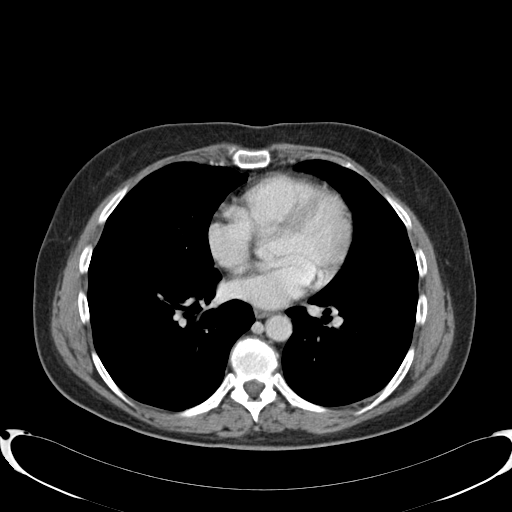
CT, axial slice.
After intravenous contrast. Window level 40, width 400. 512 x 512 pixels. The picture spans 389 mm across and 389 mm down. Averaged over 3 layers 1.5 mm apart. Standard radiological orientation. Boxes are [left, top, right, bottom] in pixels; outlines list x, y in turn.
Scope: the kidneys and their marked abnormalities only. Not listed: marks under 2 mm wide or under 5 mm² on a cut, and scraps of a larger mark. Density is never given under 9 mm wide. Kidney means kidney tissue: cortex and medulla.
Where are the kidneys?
No kidney is on this slice, which lies about 9 cm above the level of the kidneys.
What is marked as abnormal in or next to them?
None.